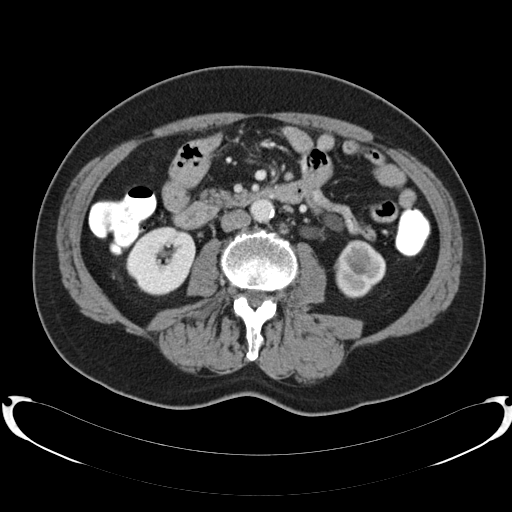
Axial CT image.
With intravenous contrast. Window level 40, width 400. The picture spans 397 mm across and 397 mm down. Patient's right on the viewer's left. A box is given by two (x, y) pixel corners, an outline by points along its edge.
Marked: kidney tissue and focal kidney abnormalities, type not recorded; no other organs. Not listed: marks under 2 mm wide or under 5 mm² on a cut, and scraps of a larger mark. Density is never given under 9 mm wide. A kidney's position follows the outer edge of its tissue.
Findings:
Right kidney (126, 225)-(197, 296). Left kidney (335, 238)-(388, 300); the slice crosses its lower third.
No focal abnormality is marked in either kidney on this image.